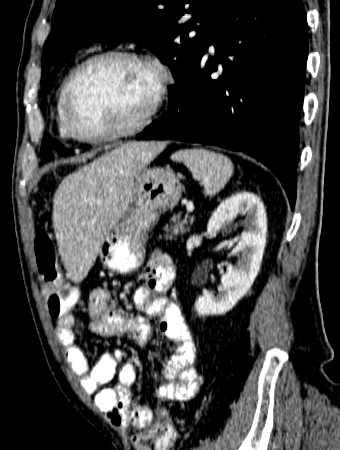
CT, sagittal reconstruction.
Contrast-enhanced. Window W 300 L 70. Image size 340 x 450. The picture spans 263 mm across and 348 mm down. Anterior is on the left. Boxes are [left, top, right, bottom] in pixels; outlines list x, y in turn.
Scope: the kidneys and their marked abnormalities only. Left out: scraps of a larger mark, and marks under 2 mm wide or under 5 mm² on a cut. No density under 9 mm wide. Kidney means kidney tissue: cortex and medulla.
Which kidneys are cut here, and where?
Left kidney [192, 190, 269, 320].
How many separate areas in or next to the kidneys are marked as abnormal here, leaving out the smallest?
None.
No abnormality is recorded in the left kidney on this cut.